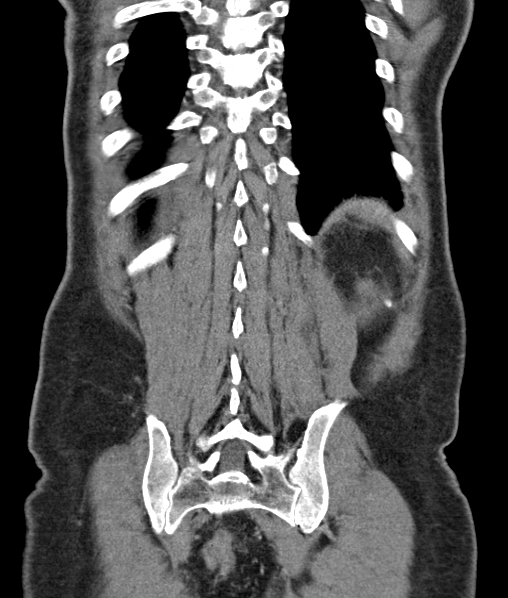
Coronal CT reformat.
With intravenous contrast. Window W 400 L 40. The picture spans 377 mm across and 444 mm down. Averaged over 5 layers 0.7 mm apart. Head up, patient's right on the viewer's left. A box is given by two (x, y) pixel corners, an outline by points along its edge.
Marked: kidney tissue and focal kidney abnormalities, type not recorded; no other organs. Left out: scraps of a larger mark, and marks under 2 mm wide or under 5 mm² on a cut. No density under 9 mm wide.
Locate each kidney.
No right kidney on this image. The left renal parenchyma is at (353, 278)-(383, 321).
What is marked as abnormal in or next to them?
The left kidney shows no marked lesion here.